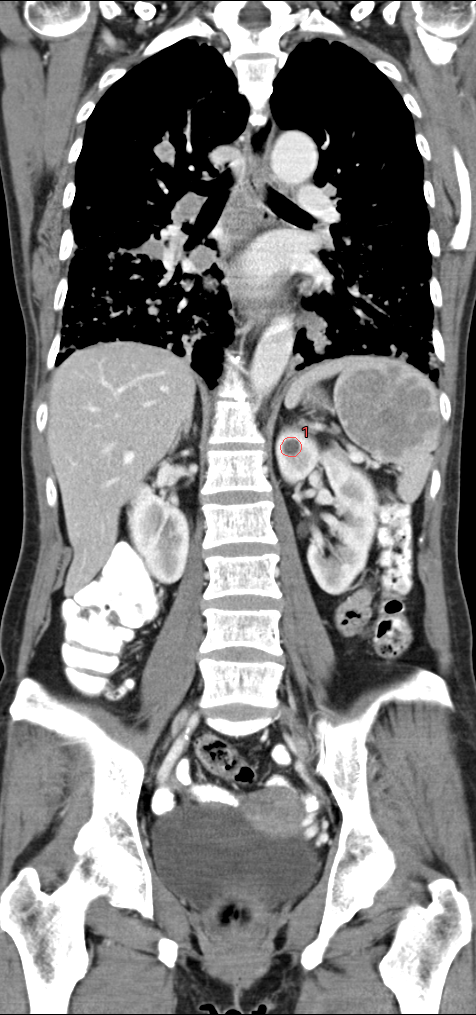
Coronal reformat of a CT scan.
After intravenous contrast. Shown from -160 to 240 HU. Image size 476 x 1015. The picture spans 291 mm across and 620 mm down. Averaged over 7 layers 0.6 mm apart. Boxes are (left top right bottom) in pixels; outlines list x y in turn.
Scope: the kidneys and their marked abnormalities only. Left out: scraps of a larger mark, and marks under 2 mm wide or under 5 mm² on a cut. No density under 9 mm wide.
Right kidney (128 484 191 586). Left kidney (274 426 380 597).
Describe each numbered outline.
1. 11 x 11 mm focal lesion of the left kidney, upper pole, about 20 HU inside, near water density, darker than the nearby kidney tissue (about 160 HU).